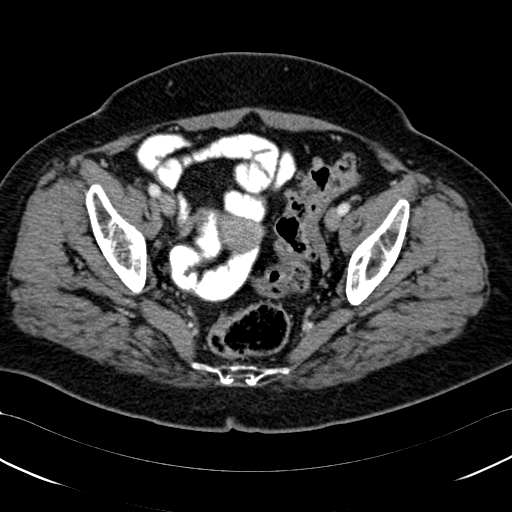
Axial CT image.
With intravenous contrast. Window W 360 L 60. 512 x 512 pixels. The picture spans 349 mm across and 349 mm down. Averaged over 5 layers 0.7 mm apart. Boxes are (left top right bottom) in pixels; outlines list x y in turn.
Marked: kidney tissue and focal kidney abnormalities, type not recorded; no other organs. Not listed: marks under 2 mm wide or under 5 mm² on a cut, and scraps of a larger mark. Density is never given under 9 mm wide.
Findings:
No kidney is on this slice, which lies about 12 cm below the level of the kidneys.